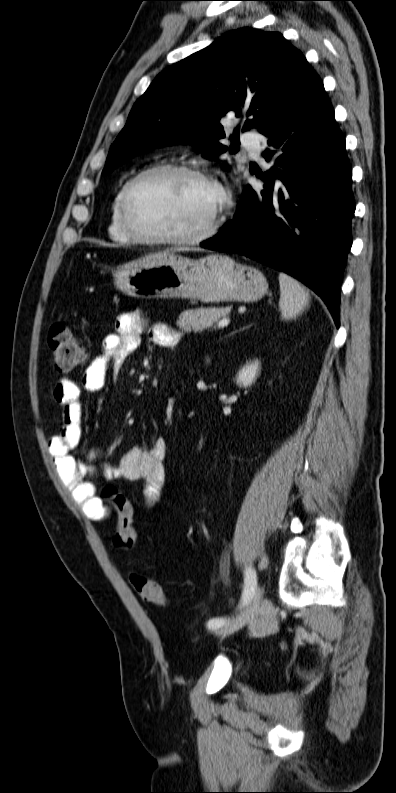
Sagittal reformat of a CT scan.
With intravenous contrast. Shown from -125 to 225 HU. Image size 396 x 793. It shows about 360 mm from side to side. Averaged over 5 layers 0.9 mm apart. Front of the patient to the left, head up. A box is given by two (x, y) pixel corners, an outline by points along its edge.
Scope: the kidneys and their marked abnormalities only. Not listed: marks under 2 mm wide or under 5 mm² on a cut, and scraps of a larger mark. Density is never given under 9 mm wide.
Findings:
Left kidney (235, 360)-(262, 389).
The left kidney shows no marked focal abnormality here.